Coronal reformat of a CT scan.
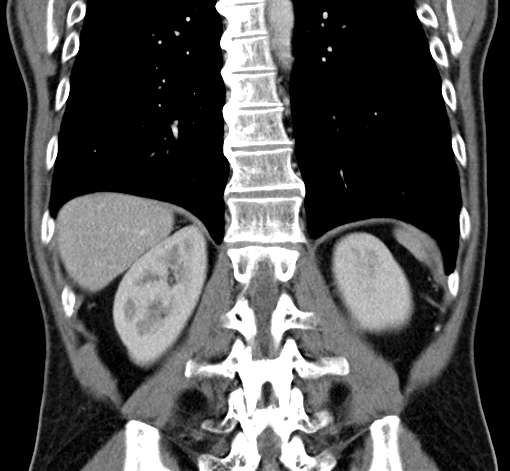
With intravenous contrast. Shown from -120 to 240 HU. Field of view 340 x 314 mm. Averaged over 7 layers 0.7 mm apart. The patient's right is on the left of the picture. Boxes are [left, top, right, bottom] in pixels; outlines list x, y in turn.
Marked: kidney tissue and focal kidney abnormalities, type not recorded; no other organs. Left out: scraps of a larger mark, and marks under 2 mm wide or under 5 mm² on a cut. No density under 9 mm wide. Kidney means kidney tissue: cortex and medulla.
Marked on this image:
Right kidney tissue: outline [186, 227, 197, 229, 201, 231, 204, 235, 206, 248, 206, 272, 204, 283, 192, 313, 174, 343, 156, 361, 144, 366, 138, 364, 131, 357, 127, 347, 121, 339, 115, 327, 113, 317, 115, 295, 124, 276, 145, 253, 160, 244, 178, 230]. Left kidney tissue: outline [352, 233, 371, 234, 381, 241, 393, 256, 404, 274, 410, 289, 412, 311, 403, 324, 394, 327, 362, 327, 357, 324, 347, 311, 335, 280, 334, 252, 338, 242].
No focal abnormality is marked in either kidney on this image.